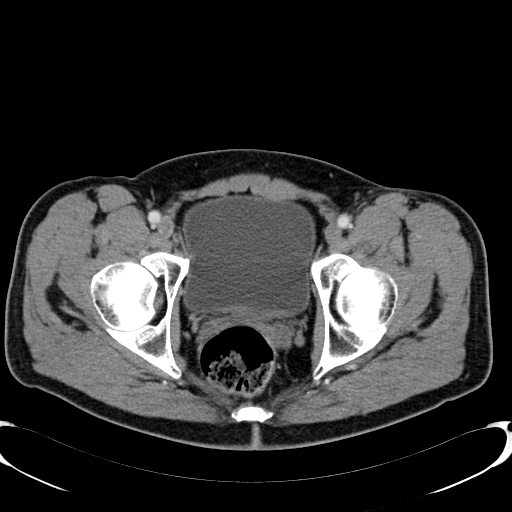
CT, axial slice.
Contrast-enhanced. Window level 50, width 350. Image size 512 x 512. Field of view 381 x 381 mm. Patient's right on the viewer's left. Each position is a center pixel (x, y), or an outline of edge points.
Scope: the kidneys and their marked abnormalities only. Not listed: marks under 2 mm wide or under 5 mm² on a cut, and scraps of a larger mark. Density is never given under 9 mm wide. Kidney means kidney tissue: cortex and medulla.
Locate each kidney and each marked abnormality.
This slice is about 20 cm below the level of the kidneys and shows no kidney.